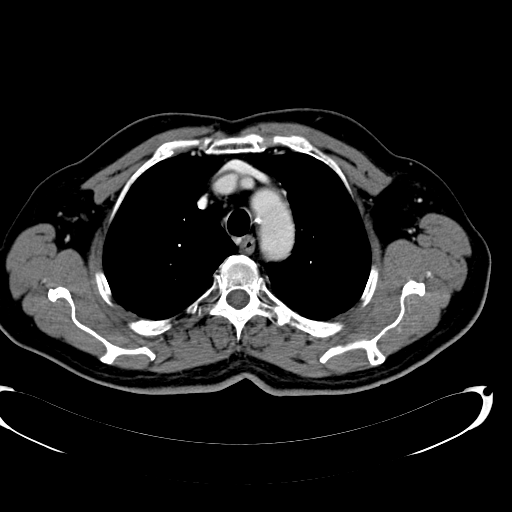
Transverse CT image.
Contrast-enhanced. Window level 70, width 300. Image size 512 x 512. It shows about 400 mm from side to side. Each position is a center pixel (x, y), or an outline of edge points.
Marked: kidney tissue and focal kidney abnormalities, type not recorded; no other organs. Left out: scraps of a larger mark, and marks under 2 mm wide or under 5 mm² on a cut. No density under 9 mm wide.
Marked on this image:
The slice lies above the level of the kidney, by roughly 24 cm; no kidney tissue is cut.